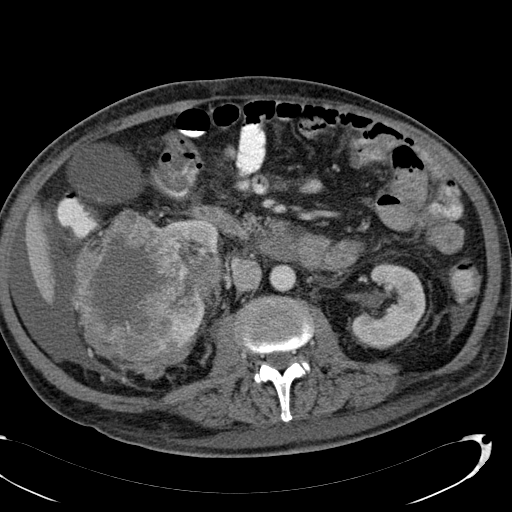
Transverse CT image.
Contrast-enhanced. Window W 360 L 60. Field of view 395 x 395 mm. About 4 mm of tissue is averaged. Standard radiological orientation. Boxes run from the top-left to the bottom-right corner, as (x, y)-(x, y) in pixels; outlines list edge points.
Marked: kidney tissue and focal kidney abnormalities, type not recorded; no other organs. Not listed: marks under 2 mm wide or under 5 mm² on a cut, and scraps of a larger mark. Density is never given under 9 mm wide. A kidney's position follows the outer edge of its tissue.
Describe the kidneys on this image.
Right kidney tissue: in three parts, (85, 222)-(112, 249), outline (188, 219) (199, 219) (207, 221) (214, 227) (218, 233) (217, 243) (219, 248) (219, 257) (215, 255) (206, 255) (201, 257) (202, 253) (198, 252) (199, 248) (195, 243) (189, 243) (187, 245) (188, 252) (182, 248) (178, 250) (175, 244) (156, 229) (156, 226) (168, 226) (171, 223) (181, 222) and outline (203, 305) (205, 305) (205, 309) (204, 310) (203, 322) (199, 331) (196, 330) (186, 343) (182, 345) (176, 344) (175, 343) (175, 336) (177, 332) (177, 320) (178, 319) (186, 319) (194, 311) (199, 309). The left renal parenchyma is at (351, 262)-(427, 349).
Lesion of the right kidney, 131 x 118 mm, outline (126, 211) (132, 211) (153, 223) (161, 233) (176, 244) (179, 252) (178, 256) (188, 268) (205, 255) (216, 255) (220, 259) (222, 265) (220, 280) (207, 302) (187, 319) (179, 319) (177, 321) (177, 333) (175, 337) (175, 342) (179, 345) (185, 343) (197, 330) (198, 333) (195, 345) (188, 355) (180, 360) (174, 367) (165, 368) (163, 370) (163, 375) (161, 378) (147, 378) (138, 371) (121, 371) (119, 366) (110, 360) (100, 356) (95, 350) (91, 349) (88, 346) (81, 332) (78, 310) (75, 309) (73, 305) (74, 274) (78, 264) (78, 258) (82, 249) (85, 246) (91, 247) (95, 245) (106, 232) (106, 230) (109, 228) (111, 222); mean about 45 HU, darker than the nearby kidney tissue (about 95 HU).
No focal abnormality is marked in the left kidney on this image.